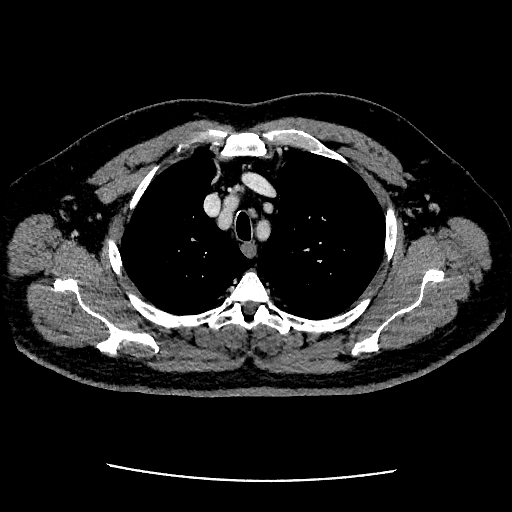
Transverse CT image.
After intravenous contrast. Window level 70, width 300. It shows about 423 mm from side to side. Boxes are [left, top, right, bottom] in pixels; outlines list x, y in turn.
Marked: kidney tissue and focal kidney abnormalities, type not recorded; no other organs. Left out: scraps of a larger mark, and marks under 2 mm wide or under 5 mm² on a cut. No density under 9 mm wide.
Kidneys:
No kidney is on this slice, which lies about 23 cm above the level of the kidneys.